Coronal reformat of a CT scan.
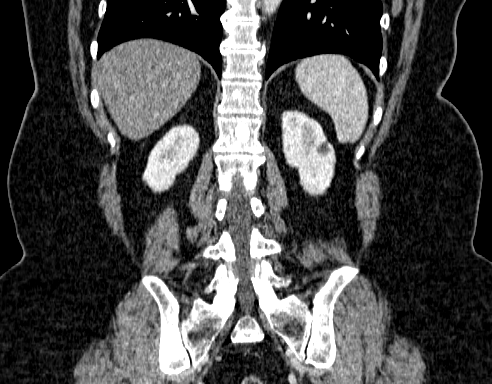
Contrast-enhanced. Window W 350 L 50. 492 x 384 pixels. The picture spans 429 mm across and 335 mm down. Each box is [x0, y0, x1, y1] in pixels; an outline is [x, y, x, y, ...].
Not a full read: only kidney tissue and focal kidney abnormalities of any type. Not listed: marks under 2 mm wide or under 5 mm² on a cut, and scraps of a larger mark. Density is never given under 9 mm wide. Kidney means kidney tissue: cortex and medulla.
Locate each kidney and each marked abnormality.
Right kidney tissue: outline [176, 126, 190, 126, 196, 131, 199, 140, 197, 152, 181, 174, 177, 175, 172, 186, 167, 191, 158, 193, 153, 191, 145, 184, 143, 180, 144, 170, 148, 164, 150, 153, 153, 148, 170, 129]. Left kidney tissue: outline [286, 110, 298, 110, 300, 112, 304, 112, 309, 117, 315, 119, 320, 124, 323, 129, 324, 135, 327, 138, 327, 141, 321, 143, 318, 146, 319, 148, 317, 149, 317, 152, 320, 155, 327, 155, 330, 152, 328, 143, 331, 143, 334, 149, 336, 157, 334, 177, 331, 180, 329, 188, 322, 195, 310, 195, 305, 191, 301, 184, 297, 168, 292, 167, 285, 158, 282, 139, 282, 115, 283, 112].
[{"finding": "focal lesion", "kidney": "left", "site": "lateral part", "size": "1.3 x 1.2 cm", "density": "mean about 15 HU, hypodense to the adjacent parenchyma (170 HU)", "location": "[316, 140, 331, 156]"}]